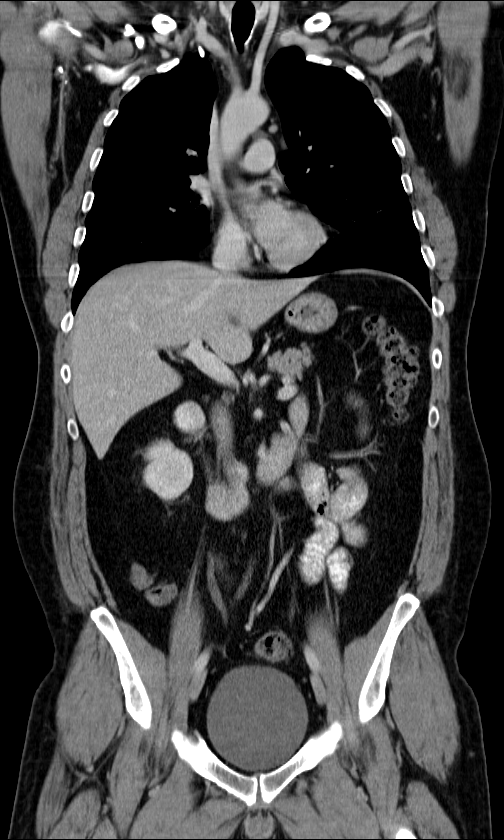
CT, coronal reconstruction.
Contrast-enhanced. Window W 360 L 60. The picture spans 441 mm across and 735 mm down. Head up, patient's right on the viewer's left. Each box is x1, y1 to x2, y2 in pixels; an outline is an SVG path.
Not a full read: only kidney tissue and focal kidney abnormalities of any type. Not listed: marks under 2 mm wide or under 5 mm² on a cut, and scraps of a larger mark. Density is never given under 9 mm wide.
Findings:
Right kidney tissue: x1=142 y1=440 x2=195 y2=504. No left kidney on this image.